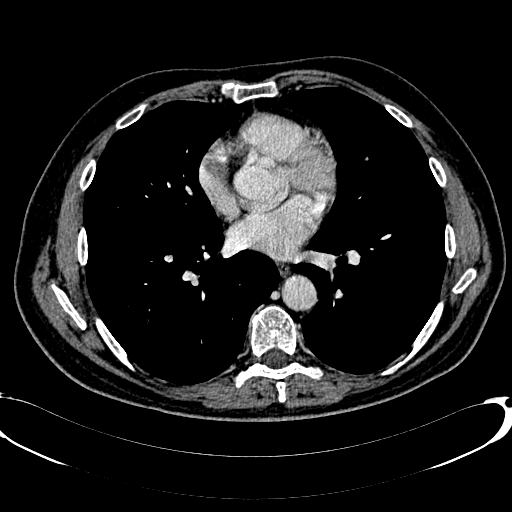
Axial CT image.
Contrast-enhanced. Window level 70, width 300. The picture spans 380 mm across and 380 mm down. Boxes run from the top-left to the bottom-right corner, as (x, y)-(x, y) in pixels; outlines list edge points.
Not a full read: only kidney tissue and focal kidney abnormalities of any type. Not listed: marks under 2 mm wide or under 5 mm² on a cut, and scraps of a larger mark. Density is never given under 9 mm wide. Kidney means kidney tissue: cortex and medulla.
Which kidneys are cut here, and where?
No kidney is on this slice, which lies roughly 9 cm above the level of the kidneys.
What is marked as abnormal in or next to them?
None.